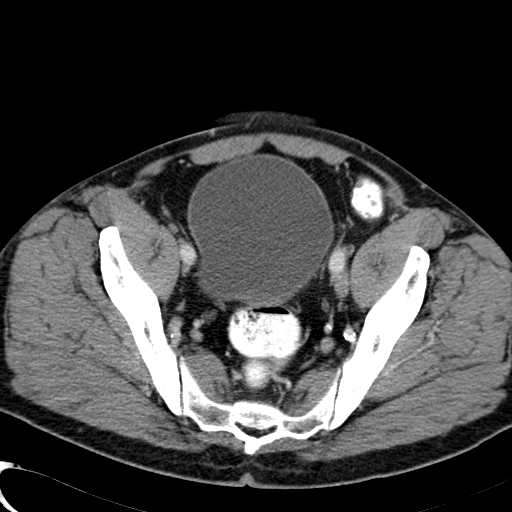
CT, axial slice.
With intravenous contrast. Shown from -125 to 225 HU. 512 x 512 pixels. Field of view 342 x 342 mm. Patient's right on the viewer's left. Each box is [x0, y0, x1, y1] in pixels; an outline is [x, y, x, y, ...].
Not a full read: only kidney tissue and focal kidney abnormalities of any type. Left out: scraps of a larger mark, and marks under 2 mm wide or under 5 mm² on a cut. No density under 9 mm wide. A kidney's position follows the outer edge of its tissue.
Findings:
The slice lies below the level of the kidneys, by about 10 cm; no kidney tissue is cut.